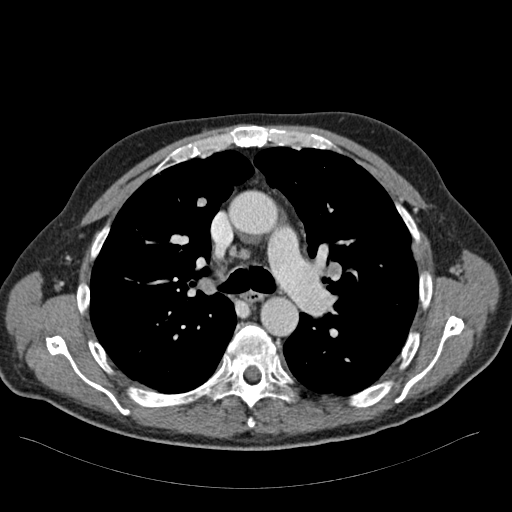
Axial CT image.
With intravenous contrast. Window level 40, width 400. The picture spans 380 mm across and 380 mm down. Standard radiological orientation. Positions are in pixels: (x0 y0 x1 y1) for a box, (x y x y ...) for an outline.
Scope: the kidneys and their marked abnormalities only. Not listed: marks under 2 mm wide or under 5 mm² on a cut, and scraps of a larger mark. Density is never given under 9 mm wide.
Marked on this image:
The slice lies above the level of the kidneys, by about 18 cm; no kidney tissue is cut.